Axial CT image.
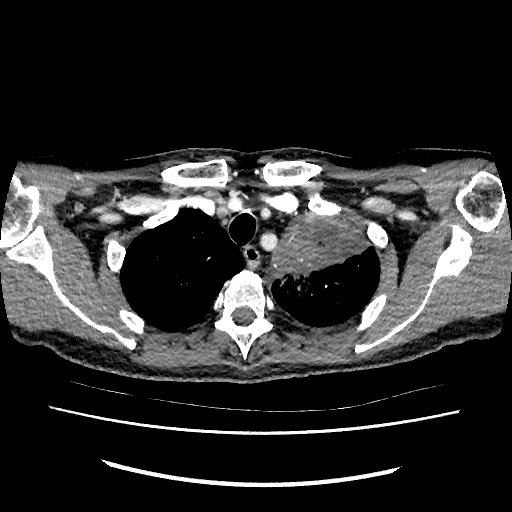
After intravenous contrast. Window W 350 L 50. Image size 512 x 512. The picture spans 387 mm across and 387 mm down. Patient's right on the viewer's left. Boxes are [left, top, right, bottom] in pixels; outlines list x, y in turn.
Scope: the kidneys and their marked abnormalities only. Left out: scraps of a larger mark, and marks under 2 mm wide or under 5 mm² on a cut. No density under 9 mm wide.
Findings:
No kidney is on this slice, which lies roughly 24 cm above the level of the kidney.